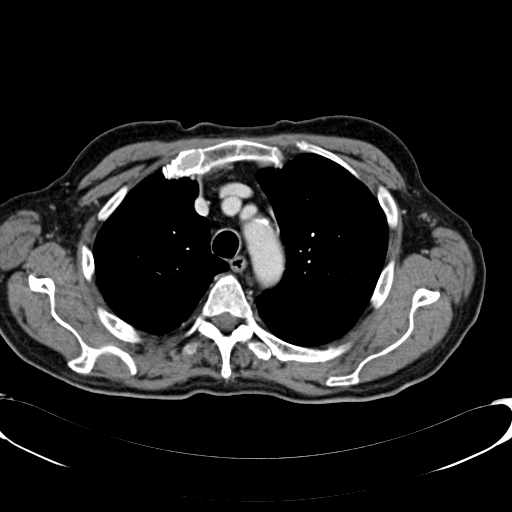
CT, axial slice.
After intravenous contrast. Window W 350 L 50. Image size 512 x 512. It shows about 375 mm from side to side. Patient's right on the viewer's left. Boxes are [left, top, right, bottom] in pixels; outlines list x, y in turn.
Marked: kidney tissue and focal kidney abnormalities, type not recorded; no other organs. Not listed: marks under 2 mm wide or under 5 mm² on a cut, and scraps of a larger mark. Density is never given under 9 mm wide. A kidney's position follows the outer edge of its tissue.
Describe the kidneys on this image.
No kidney is on this slice, which lies roughly 21 cm above the level of the kidneys.